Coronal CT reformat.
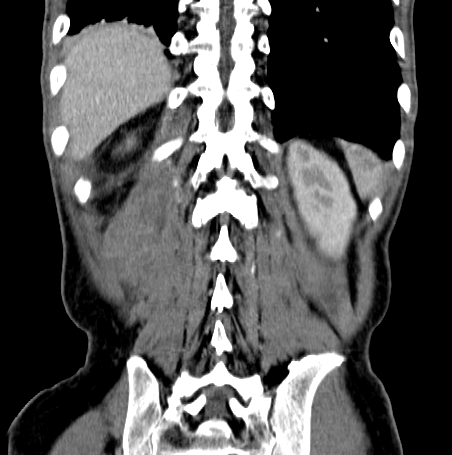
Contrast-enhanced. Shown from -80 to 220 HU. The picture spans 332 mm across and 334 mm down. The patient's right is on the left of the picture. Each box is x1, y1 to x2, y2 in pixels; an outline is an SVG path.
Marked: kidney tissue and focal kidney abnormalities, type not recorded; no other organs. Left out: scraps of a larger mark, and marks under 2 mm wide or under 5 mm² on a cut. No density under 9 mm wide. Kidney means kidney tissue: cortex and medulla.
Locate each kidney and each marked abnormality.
The right renal parenchyma is at x1=117 y1=134 x2=139 y2=152. Left kidney tissue: x1=285 y1=138 x2=358 y2=255.
No lesion is recorded in either kidney on this cut.